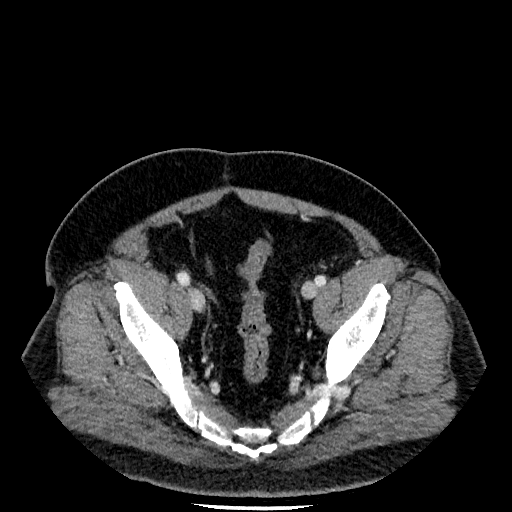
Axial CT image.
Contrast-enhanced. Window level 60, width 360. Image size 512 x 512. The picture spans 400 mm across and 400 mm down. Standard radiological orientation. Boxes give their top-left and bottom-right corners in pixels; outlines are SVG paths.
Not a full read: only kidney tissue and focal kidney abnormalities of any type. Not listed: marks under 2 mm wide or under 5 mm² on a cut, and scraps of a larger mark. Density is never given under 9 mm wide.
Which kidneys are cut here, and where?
No kidney is on this slice, which lies roughly 11 cm below the level of the kidney.
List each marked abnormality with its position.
None.